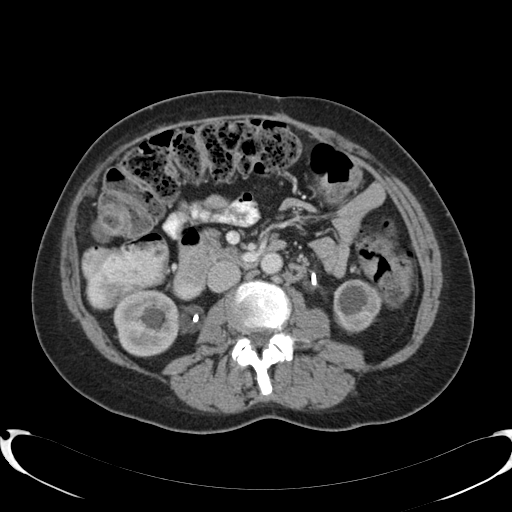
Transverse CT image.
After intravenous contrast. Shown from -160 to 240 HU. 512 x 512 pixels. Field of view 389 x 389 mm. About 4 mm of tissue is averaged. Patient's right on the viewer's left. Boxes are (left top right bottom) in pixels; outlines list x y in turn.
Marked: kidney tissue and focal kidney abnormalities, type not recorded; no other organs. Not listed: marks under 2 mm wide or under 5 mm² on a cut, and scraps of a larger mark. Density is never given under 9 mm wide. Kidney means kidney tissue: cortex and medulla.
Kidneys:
Right kidney tissue: outline (142 291 163 293 163 295 173 303 175 309 175 310 177 308 178 310 178 335 175 336 171 345 152 355 138 355 129 352 123 345 118 333 118 329 114 322 114 310 116 310 118 305 129 296), cut through its lower pole. Left kidney tissue: outline (350 280 361 280 363 282 370 284 378 291 380 297 381 307 378 315 375 317 374 321 361 332 349 332 348 330 342 328 338 324 336 317 334 316 335 292 338 287 345 283 346 281), cut through its lower pole.
No focal abnormality is marked in either kidney on this image.